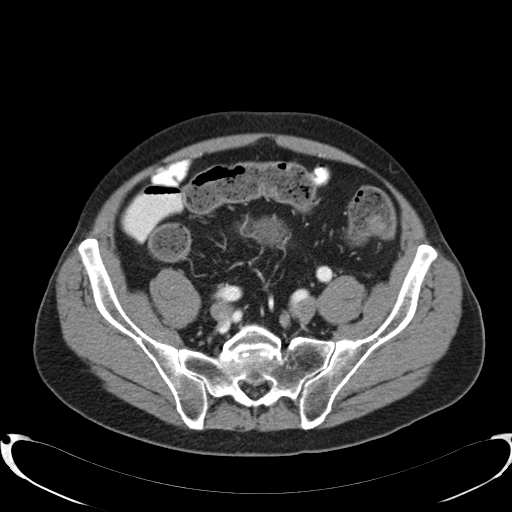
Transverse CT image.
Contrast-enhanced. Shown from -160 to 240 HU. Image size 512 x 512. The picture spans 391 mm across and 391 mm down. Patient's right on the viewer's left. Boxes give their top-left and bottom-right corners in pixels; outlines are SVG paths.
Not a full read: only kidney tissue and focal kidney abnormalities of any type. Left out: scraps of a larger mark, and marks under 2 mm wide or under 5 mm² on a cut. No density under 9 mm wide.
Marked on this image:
No kidney is on this slice, which lies about 7 cm below the level of the kidney.